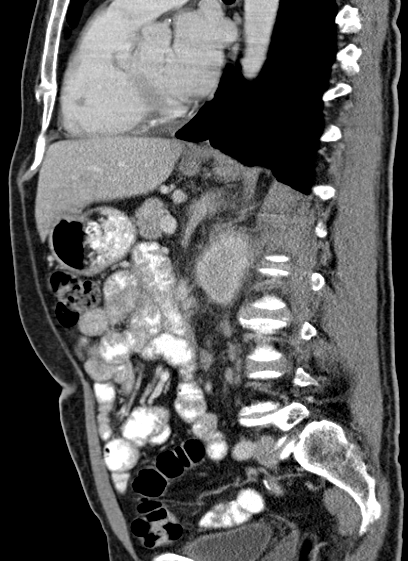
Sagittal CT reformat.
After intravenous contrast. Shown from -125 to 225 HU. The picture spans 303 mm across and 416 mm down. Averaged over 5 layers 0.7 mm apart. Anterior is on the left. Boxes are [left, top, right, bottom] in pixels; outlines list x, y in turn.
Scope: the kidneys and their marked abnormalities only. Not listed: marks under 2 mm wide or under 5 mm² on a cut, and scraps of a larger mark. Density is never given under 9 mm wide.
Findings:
The left renal parenchyma is at [195, 236, 255, 305].